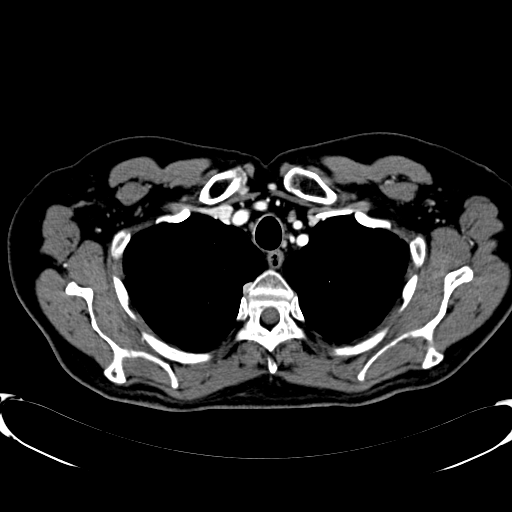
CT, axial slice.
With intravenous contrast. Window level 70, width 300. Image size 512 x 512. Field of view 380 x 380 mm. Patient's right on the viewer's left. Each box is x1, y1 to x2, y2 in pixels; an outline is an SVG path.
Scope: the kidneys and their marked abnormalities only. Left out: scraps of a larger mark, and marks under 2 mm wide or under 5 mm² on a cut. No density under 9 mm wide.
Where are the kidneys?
The slice lies above the level of the kidneys, by about 27 cm; no kidney tissue is cut.
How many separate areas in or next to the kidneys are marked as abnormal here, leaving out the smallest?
None.